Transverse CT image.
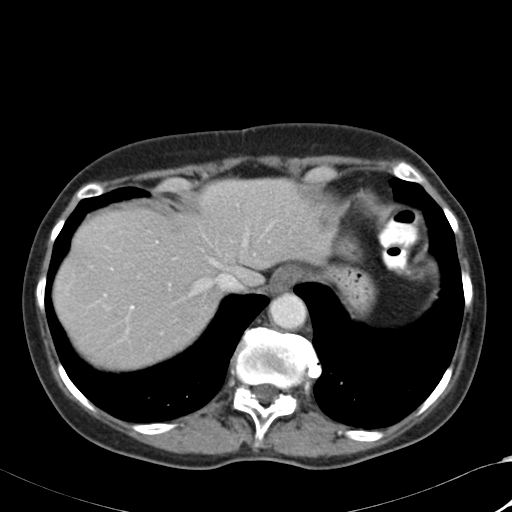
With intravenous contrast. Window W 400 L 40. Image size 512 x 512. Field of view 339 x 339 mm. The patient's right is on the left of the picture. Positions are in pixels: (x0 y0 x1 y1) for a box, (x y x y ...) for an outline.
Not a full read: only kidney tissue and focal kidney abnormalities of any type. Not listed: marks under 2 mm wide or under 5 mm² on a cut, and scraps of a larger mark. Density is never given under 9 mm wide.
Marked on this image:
No kidney is on this slice, which lies about 3 cm above the level of the kidney.